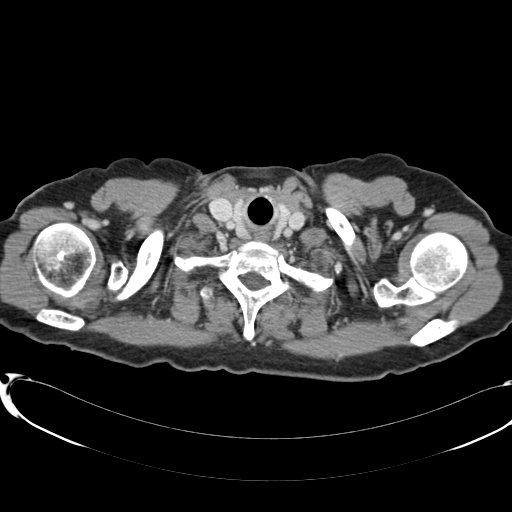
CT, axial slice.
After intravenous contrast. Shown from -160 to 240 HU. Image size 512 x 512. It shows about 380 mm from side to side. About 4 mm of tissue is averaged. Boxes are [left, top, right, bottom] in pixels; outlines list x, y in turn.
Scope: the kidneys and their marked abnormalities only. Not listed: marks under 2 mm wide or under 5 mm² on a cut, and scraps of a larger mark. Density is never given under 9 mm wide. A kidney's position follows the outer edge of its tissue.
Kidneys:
This slice is roughly 30 cm above the level of the kidneys and shows no kidney.